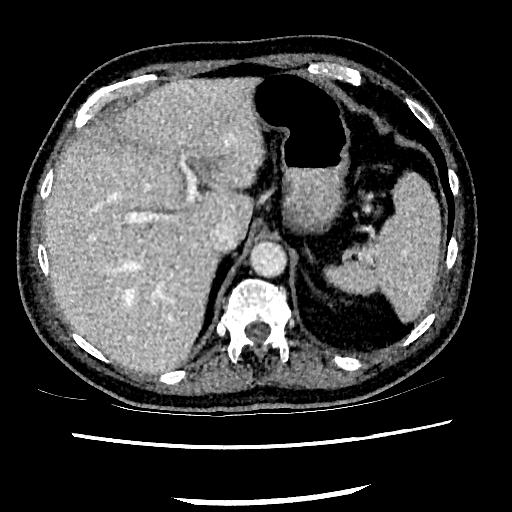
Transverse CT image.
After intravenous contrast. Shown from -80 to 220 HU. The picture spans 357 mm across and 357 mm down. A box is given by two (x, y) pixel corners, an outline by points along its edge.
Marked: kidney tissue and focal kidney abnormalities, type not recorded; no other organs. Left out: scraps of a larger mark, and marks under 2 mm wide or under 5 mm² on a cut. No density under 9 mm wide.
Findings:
No kidney is on this slice, which lies less than 3 cm above the level of the kidneys.